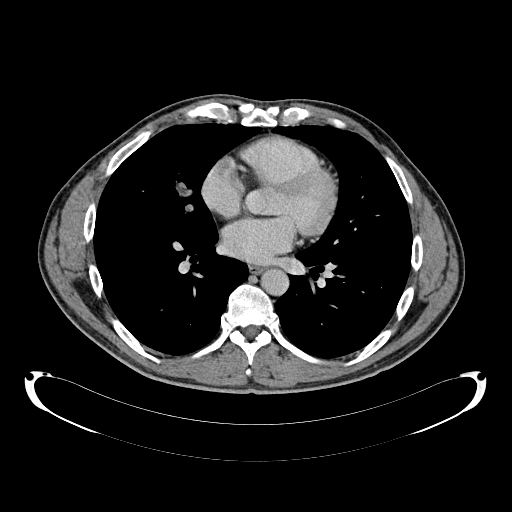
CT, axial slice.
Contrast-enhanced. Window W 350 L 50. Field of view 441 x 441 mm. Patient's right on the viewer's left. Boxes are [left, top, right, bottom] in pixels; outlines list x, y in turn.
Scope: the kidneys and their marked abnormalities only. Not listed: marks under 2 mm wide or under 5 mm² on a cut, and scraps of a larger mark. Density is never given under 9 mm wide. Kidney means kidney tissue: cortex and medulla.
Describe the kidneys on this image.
This slice is roughly 12 cm above the level of the kidneys and shows no kidney.